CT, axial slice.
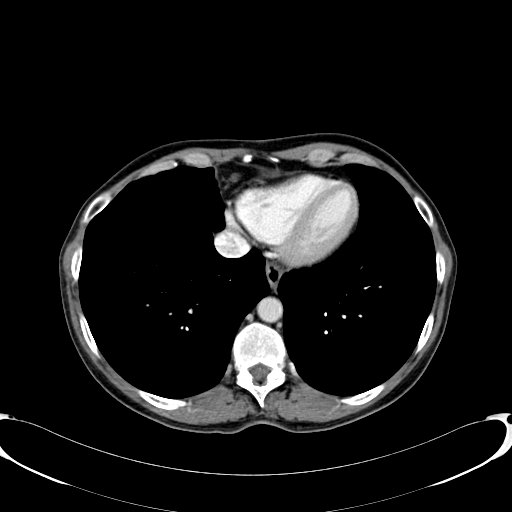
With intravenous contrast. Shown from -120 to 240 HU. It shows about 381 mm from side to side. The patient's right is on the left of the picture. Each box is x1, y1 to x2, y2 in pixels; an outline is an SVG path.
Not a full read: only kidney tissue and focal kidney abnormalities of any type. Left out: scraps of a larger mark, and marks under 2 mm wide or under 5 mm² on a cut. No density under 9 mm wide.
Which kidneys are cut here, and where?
The slice lies above the level of the kidneys, by roughly 6 cm; no kidney tissue is cut.
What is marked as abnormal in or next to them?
None.